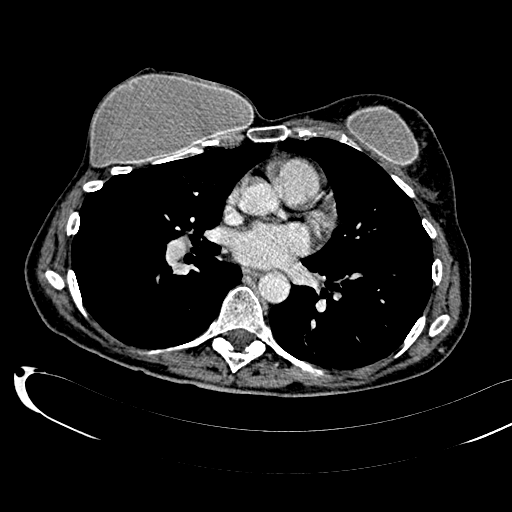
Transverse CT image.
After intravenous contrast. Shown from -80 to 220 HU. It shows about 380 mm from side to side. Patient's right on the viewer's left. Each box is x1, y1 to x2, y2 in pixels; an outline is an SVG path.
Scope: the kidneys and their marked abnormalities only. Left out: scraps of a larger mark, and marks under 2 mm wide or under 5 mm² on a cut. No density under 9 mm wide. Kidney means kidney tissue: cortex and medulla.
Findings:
The slice lies above the level of the kidneys, by roughly 10 cm; no kidney tissue is cut.